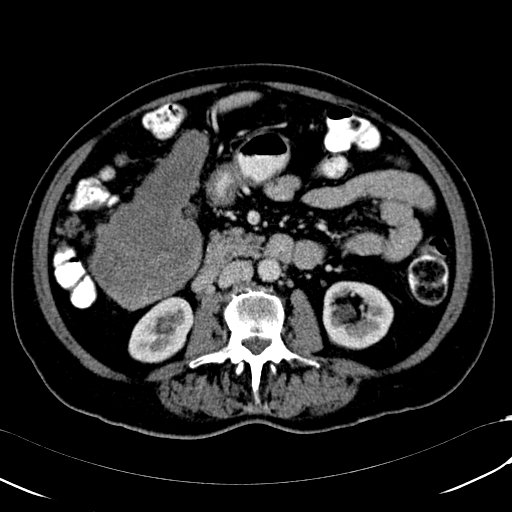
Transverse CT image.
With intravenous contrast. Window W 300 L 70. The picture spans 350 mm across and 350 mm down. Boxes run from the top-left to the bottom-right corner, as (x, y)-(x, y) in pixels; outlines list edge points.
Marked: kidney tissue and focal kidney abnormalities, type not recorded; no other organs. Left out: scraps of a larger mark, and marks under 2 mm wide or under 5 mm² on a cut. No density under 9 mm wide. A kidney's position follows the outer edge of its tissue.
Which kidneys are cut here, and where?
Right kidney tissue: (128, 295)-(194, 364). Left kidney tissue: (321, 280)-(395, 350).
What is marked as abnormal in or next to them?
No focal abnormality is marked in either kidney on this image.